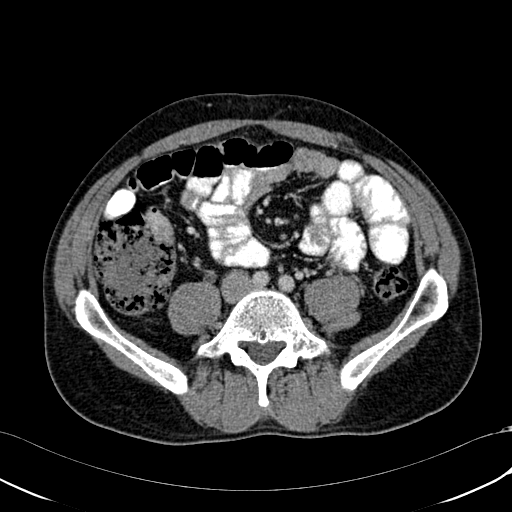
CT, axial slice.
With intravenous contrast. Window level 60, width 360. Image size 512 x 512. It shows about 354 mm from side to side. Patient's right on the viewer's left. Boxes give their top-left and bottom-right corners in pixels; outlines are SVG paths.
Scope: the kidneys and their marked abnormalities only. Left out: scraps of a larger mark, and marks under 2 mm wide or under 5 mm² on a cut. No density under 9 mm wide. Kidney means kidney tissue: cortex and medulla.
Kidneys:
This slice is roughly 3 cm below the level of the kidneys and shows no kidney.